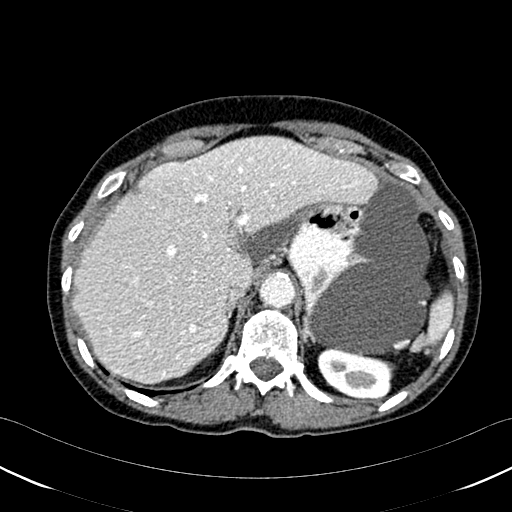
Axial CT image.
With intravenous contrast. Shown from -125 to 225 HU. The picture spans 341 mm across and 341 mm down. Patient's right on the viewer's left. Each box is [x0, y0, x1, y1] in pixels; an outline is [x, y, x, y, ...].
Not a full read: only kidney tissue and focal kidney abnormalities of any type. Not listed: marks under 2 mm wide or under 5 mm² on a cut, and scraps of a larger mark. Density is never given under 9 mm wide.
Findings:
No right kidney on this image. The left renal parenchyma is at [318, 348, 392, 400], at the level of its upper pole.
No lesion is recorded in the left kidney on this cut.